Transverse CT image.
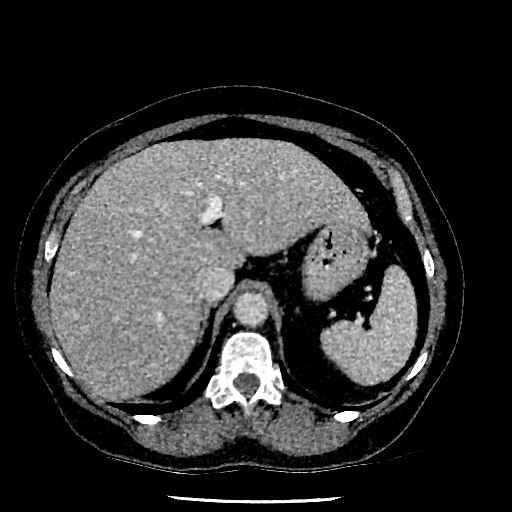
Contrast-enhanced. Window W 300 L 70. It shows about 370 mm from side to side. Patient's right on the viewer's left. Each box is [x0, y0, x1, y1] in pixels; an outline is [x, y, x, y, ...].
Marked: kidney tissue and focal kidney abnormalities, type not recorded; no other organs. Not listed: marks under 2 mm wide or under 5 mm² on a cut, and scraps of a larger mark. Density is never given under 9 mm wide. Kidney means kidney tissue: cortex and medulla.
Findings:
The slice lies above the level of the kidneys, by less than 3 cm; no kidney tissue is cut.